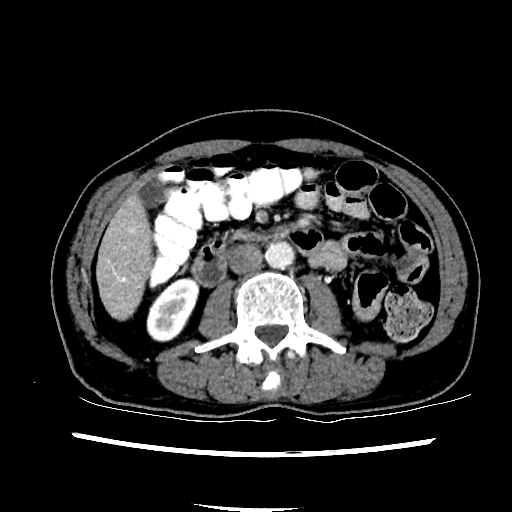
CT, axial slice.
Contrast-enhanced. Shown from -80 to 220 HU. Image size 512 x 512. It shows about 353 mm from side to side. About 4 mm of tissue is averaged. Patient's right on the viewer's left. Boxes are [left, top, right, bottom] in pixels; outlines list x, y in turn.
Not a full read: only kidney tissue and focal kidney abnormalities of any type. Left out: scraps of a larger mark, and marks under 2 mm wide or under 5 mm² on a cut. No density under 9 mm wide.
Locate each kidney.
The right renal parenchyma is at [144, 276, 201, 343]; the slice crosses its lower pole. No left kidney on this image.
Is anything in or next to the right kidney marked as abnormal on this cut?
No. No focal abnormality is marked in the right kidney on this image.
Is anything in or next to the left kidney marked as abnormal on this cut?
No.